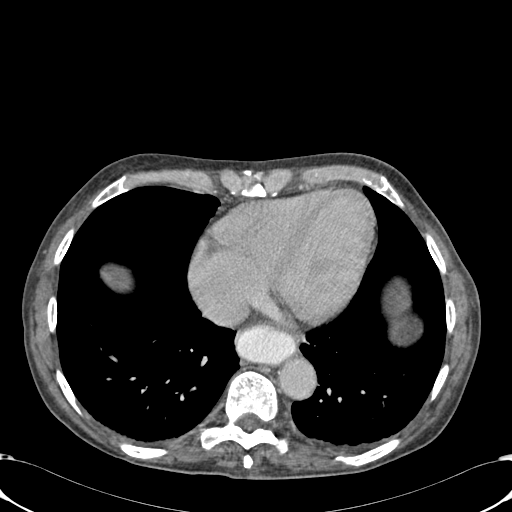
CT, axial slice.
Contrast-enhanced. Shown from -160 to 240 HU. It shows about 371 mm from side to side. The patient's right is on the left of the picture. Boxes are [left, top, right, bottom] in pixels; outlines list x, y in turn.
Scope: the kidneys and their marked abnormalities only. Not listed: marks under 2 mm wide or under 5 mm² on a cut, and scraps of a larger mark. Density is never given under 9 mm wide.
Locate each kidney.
This slice is roughly 12 cm above the level of the kidneys and shows no kidney.
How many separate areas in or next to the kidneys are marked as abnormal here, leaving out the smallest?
None.